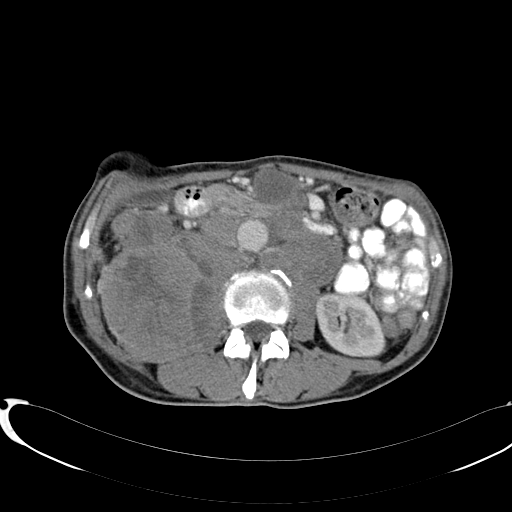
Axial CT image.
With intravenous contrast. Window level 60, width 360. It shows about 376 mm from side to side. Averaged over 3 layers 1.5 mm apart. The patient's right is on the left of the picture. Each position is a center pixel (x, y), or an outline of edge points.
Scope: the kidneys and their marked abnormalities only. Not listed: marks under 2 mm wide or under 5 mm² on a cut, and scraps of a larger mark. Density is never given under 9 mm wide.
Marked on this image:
No right kidney on this image. Left kidney tissue: outline (331, 293) (345, 297) (357, 298) (367, 303) (373, 309) (379, 318) (381, 330) (386, 339) (386, 345) (382, 353) (375, 357) (351, 357) (335, 350) (325, 340) (319, 327) (317, 318) (317, 302) (321, 299) (323, 295), cut through its lower pole.
No lesion is recorded in the left kidney on this cut.